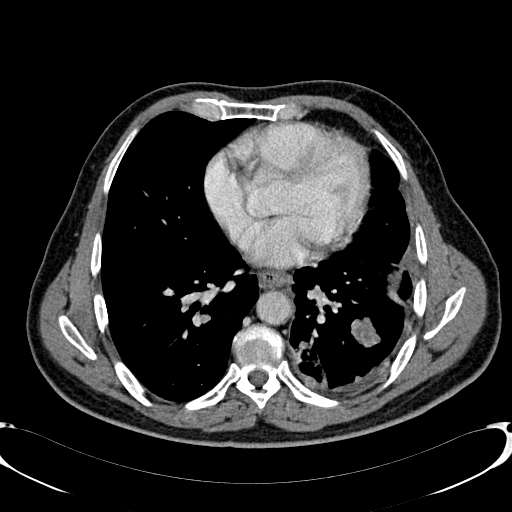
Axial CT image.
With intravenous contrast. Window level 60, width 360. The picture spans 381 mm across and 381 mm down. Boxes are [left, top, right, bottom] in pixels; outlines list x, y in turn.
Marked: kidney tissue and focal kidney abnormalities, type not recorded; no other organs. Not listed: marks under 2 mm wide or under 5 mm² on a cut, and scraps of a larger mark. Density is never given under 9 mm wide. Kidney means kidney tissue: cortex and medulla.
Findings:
The slice lies above the level of the kidneys, by roughly 12 cm; no kidney tissue is cut.